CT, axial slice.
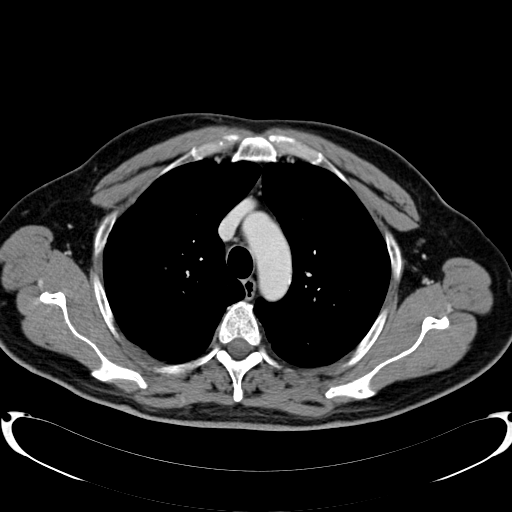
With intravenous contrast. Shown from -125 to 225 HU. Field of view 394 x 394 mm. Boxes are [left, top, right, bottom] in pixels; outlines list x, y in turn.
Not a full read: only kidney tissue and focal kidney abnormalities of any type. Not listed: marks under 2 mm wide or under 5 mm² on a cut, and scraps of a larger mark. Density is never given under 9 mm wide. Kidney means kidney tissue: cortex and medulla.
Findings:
The slice lies above the level of the kidneys, by about 20 cm; no kidney tissue is cut.